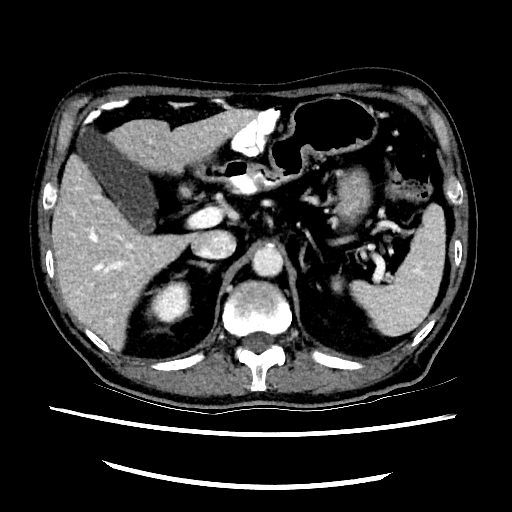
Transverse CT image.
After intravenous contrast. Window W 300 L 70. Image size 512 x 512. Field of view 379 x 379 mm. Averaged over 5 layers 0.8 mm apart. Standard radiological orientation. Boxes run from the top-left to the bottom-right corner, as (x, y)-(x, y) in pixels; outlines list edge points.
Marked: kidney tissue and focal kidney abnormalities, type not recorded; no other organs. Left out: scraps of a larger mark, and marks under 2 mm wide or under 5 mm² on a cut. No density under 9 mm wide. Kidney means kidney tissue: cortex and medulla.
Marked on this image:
Right kidney tissue: outline (174, 282) (182, 282) (183, 284) (188, 286) (189, 292) (188, 311) (184, 315) (177, 317) (174, 320) (161, 320) (155, 316) (151, 301) (157, 295) (159, 290) (161, 290) (165, 286) (173, 284), cut through its upper pole. Left kidney (329, 274)-(346, 295).
No focal abnormality is marked in either kidney on this image.